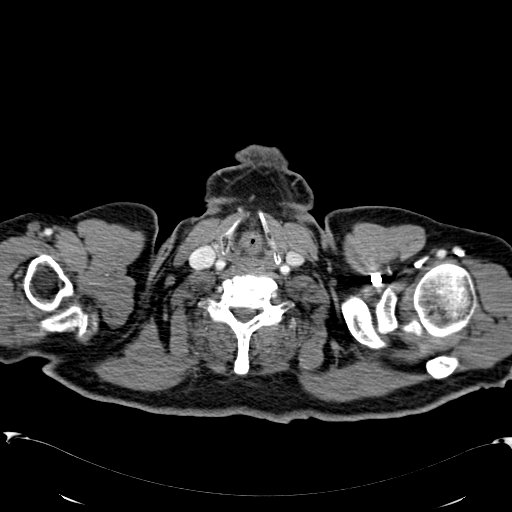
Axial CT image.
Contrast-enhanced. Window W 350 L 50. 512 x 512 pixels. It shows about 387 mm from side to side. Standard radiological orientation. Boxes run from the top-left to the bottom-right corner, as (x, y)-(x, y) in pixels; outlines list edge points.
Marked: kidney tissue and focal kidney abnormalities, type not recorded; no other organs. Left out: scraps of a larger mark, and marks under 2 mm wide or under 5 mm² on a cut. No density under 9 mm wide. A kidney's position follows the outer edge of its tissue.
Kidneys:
This slice is about 28 cm above the level of the kidneys and shows no kidney.